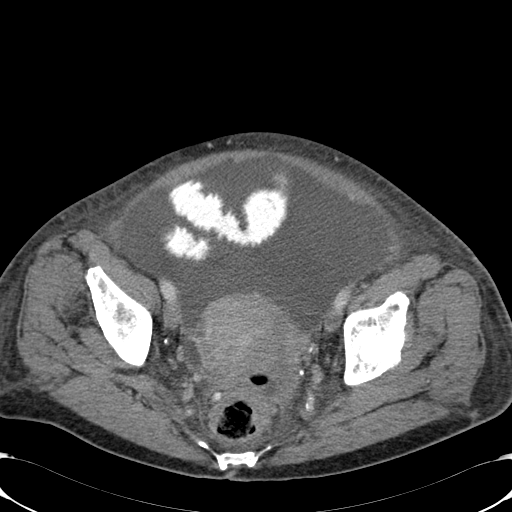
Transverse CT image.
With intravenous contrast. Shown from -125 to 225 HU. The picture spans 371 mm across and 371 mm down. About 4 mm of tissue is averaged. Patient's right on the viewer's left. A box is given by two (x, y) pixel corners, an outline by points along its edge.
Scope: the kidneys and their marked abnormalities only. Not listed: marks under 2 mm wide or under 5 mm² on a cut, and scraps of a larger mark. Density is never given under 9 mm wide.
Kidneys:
No kidney is on this slice, which lies roughly 12 cm below the level of the kidneys.